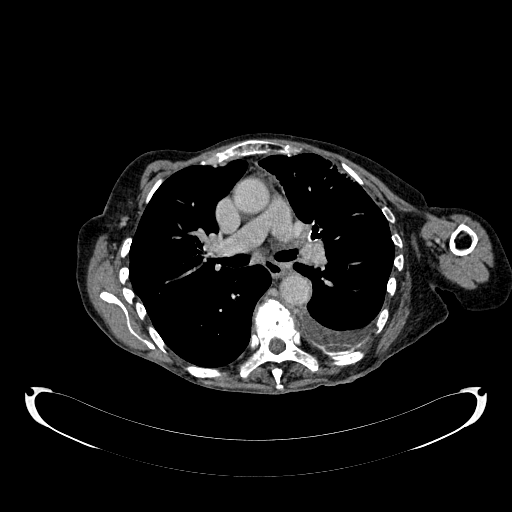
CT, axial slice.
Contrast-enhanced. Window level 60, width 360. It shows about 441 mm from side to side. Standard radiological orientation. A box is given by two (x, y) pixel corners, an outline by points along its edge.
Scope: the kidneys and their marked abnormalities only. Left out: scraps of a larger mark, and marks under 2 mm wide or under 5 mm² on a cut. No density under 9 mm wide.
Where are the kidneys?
This slice is roughly 12 cm above the level of the kidneys and shows no kidney.
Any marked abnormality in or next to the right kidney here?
No.
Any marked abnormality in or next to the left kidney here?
No.